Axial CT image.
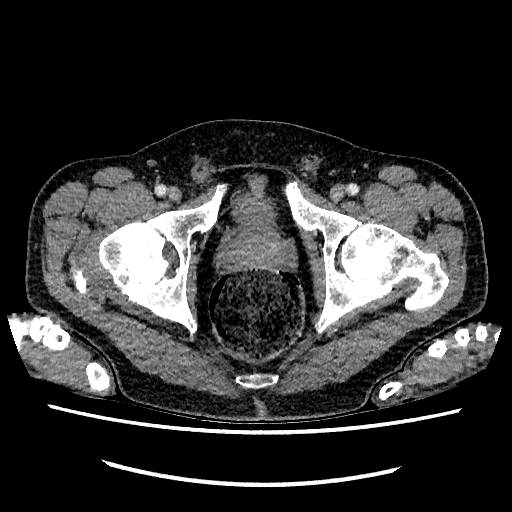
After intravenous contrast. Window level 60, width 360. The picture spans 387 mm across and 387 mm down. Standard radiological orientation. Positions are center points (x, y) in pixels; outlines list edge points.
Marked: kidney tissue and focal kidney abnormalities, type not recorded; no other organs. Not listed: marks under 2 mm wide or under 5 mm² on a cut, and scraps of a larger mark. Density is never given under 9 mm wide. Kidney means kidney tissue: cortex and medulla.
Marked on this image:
This slice is about 19 cm below the level of the kidney and shows no kidney.